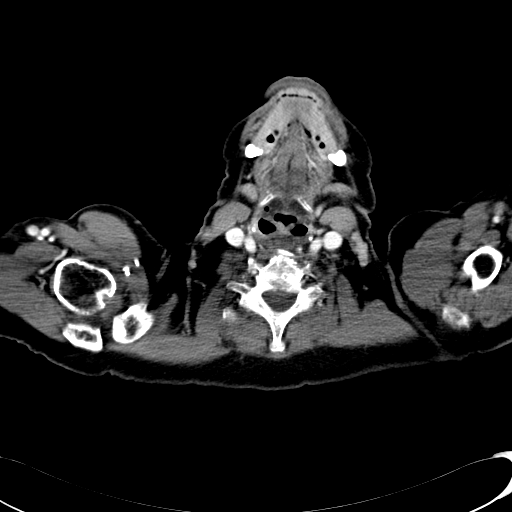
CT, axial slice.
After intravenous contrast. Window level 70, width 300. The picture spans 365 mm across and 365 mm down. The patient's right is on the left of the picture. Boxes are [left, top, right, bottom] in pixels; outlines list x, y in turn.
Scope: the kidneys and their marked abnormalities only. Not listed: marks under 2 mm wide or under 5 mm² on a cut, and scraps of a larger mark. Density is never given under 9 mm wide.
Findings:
This slice is roughly 26 cm above the level of the kidneys and shows no kidney.